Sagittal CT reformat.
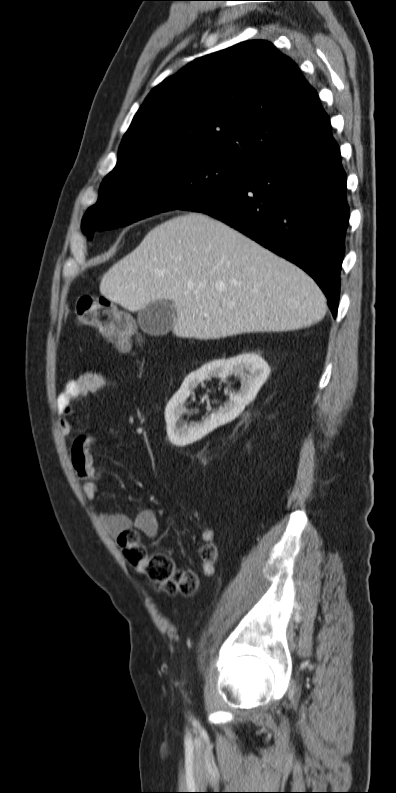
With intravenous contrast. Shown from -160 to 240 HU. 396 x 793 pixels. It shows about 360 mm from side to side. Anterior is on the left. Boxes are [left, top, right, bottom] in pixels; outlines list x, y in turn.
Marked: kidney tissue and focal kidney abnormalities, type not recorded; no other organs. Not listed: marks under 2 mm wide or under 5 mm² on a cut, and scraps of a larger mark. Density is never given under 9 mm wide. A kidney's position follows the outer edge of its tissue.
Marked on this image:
The right renal parenchyma is at [163, 349, 273, 449].
| Finding | Site and notes | Size | Density | Location |
|---|---|---|---|---|
| lesion, right kidney | anterior part | 1.1 x 0.8 cm | - | [174, 417, 186, 431] |